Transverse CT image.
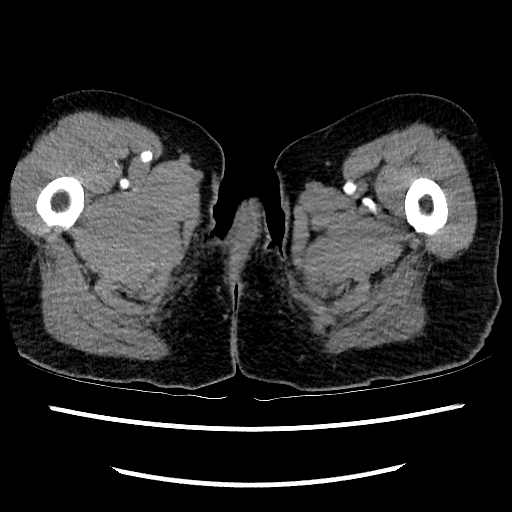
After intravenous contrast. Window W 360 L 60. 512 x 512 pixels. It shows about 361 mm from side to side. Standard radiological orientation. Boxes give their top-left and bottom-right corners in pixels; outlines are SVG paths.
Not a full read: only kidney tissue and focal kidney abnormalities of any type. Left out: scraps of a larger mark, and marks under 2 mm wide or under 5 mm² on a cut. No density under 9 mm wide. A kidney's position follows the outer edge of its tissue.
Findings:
The slice lies below the level of the kidneys, by roughly 22 cm; no kidney tissue is cut.